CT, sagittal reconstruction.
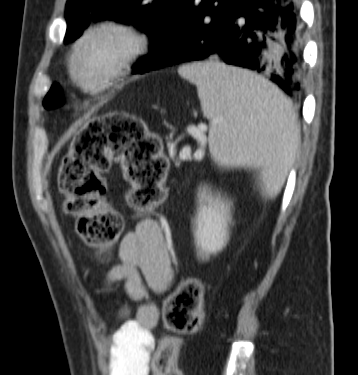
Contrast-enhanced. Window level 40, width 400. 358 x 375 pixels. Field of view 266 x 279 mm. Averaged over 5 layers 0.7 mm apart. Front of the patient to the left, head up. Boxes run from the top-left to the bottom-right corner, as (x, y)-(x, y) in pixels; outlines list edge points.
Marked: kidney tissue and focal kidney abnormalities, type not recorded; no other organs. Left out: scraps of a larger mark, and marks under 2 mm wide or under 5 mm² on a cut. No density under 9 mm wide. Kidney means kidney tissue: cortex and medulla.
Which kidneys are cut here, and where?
Left kidney tissue: outline (202, 186) (209, 188) (227, 201) (230, 204) (231, 208) (231, 225) (229, 227) (229, 239) (226, 246) (217, 254) (208, 257) (204, 257) (199, 253) (196, 247) (196, 241) (194, 237) (196, 210) (199, 202) (199, 190).
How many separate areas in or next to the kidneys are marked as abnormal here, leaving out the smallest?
None.
No lesion is recorded in the left kidney on this cut.